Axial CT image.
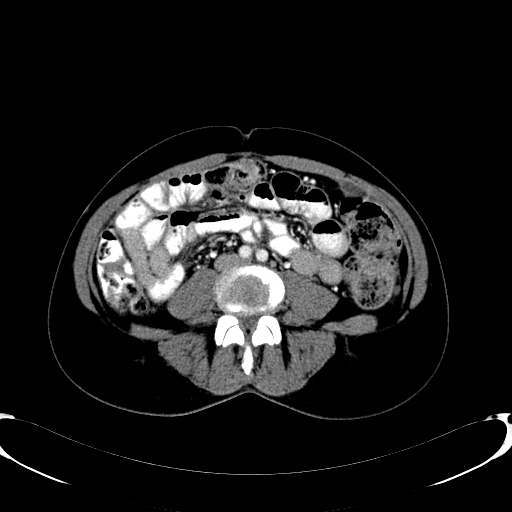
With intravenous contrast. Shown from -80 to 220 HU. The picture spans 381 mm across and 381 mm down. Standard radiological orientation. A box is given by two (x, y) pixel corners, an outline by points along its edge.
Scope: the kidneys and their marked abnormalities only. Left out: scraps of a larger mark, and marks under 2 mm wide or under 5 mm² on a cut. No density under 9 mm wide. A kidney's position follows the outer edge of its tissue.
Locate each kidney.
This slice is less than 3 cm below the level of the kidneys and shows no kidney.
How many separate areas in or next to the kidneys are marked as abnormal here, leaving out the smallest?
None.